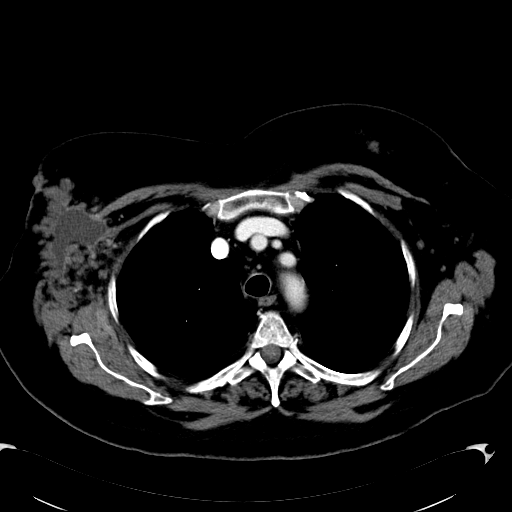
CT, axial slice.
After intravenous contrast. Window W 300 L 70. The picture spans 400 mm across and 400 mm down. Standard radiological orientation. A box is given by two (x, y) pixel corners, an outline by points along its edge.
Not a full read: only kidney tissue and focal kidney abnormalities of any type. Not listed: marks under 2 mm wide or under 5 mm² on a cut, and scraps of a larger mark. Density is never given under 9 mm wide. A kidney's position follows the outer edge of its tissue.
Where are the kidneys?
The slice lies above the level of the kidneys, by roughly 19 cm; no kidney tissue is cut.
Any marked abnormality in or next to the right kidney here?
No.
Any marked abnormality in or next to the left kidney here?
No.